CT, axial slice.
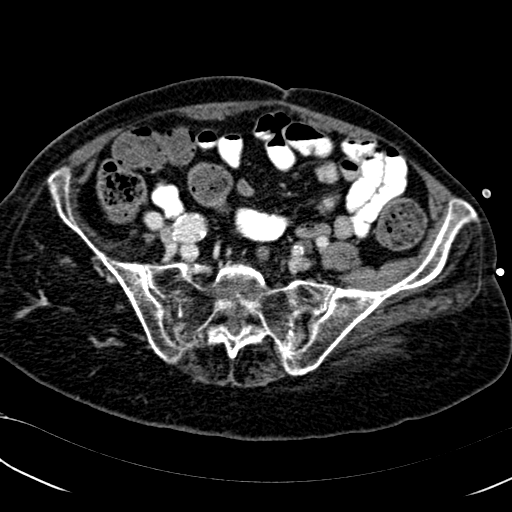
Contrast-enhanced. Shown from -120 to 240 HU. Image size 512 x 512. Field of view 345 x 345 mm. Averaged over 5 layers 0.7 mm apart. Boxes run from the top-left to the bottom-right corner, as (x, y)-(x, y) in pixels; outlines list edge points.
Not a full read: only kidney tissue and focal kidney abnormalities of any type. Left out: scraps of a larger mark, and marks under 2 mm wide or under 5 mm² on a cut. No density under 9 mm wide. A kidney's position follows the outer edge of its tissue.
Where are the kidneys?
The slice lies below the level of the kidney, by roughly 9 cm; no kidney tissue is cut.
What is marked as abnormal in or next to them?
None.